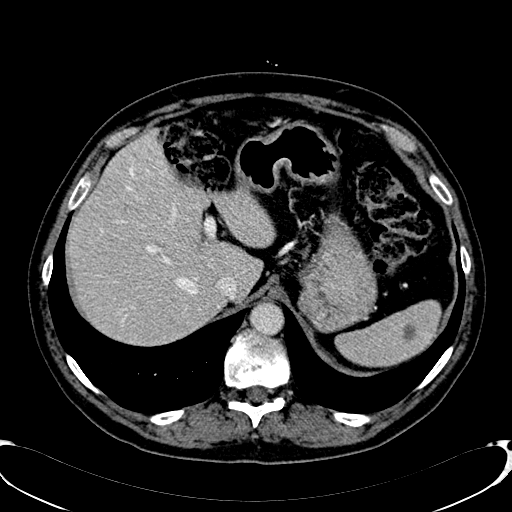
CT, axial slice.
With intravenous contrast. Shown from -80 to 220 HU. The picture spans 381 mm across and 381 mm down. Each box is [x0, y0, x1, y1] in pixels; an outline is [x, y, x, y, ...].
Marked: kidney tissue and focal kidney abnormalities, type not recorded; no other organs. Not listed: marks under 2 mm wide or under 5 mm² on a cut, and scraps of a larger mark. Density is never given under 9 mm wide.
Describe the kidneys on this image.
This slice is roughly 4 cm above the level of the kidneys and shows no kidney.